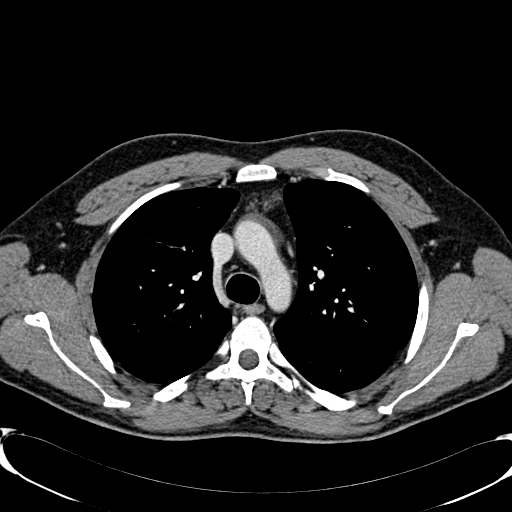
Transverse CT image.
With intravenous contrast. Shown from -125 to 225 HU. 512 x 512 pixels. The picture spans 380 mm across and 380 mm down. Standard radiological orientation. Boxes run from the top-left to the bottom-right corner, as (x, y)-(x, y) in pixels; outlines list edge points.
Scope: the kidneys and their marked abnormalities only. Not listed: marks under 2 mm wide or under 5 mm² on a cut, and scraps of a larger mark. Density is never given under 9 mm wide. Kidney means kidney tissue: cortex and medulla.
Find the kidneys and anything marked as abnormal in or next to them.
No kidney is on this slice, which lies roughly 17 cm above the level of the kidneys.